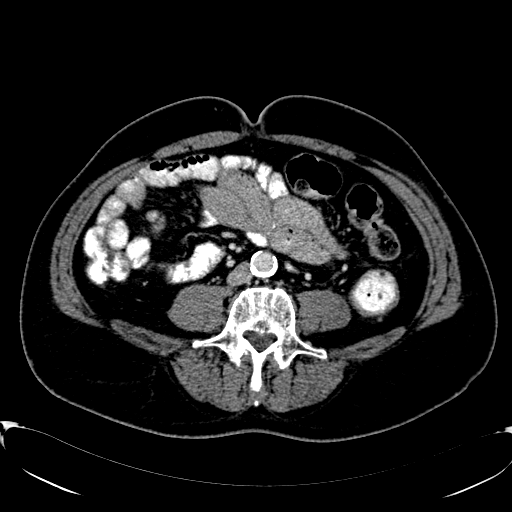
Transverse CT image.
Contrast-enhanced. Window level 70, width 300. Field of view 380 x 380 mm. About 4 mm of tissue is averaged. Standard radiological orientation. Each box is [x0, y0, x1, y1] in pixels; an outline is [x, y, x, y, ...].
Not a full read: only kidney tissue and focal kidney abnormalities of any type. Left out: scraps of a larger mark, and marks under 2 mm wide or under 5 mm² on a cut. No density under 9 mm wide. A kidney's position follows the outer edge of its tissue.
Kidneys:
The slice lies below the level of the kidney, by less than 3 cm; no kidney tissue is cut.